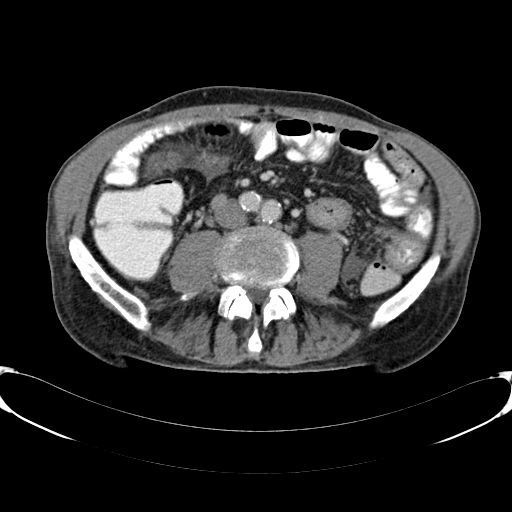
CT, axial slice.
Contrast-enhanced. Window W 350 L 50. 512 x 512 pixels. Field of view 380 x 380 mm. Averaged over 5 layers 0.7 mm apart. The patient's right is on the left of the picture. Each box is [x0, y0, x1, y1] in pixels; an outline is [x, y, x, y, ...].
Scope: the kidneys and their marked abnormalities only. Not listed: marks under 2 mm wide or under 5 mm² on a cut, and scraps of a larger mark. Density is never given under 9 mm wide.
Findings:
The slice lies below the level of the kidneys, by about 5 cm; no kidney tissue is cut.